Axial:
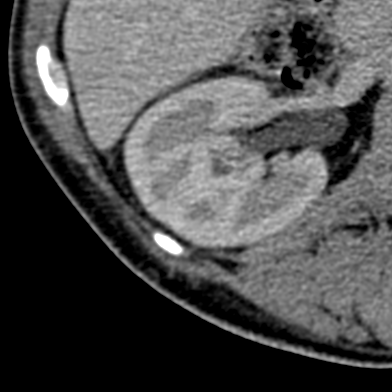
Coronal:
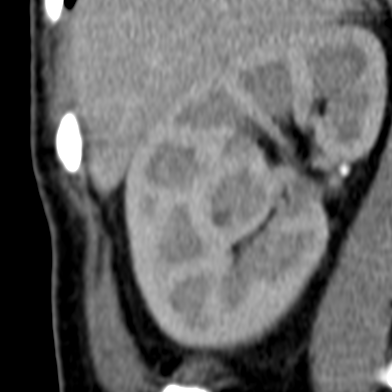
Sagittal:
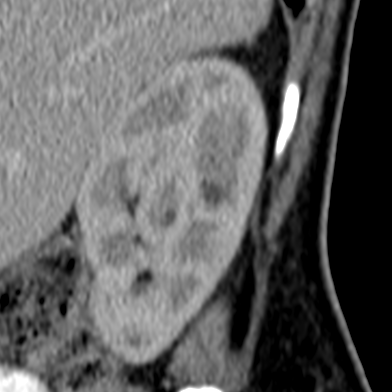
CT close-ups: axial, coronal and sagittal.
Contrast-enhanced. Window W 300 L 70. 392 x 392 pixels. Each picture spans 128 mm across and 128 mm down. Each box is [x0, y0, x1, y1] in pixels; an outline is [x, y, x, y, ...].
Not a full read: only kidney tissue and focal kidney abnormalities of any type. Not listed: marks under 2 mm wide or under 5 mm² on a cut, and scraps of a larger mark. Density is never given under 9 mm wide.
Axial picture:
Right kidney tissue: [120, 74, 333, 251]; the slice crosses its interpolar region.
Focal abnormality of the right kidney, at [197, 204, 209, 216]; seen only at its margin on this cut.
Focal abnormality of the right kidney, 8 mm, at [210, 156, 238, 179].
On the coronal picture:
Right kidney tissue: [121, 24, 391, 353].
- Right renal focal abnormality, at [210, 211, 235, 224].
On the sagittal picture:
Right kidney tissue: [73, 53, 271, 372].
Right renal focal abnormality, at [160, 210, 178, 223]; smaller than 5 mm in this plane.
The right kidney has a focal abnormality of 10 mm, posterior interpolar region, at [199, 178, 230, 208].
The focal abnormality at [210, 156, 238, 179] (axial), [210, 211, 235, 224] (coronal) and [160, 210, 178, 223] (sagittal) is one and the same: right kidney, at the junction of the lower pole and interpolar region, 8 mm on the axial cut.